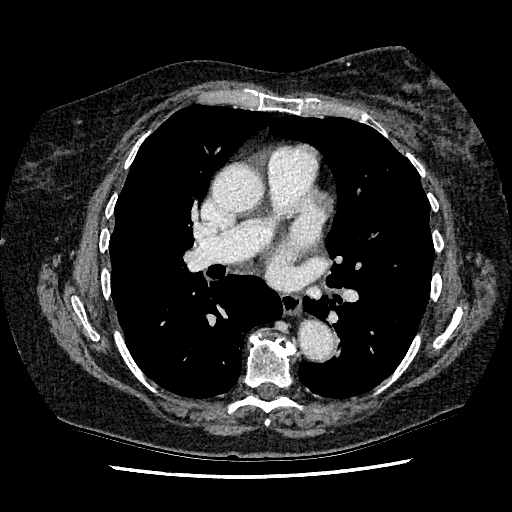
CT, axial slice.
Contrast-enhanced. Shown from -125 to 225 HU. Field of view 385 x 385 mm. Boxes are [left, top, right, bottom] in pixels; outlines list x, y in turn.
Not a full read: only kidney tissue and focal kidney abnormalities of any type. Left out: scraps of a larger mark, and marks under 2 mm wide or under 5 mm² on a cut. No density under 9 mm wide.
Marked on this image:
The slice lies above the level of the kidneys, by roughly 8 cm; no kidney tissue is cut.